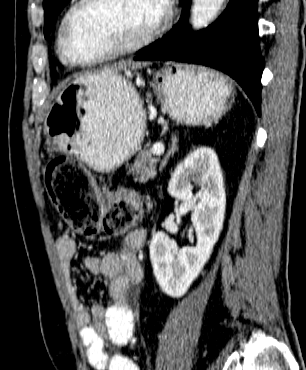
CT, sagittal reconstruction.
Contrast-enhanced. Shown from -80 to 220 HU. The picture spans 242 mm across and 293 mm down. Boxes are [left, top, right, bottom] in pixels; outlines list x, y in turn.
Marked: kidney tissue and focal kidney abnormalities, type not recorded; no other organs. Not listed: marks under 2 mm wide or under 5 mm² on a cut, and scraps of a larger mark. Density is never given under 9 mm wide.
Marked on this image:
The left renal parenchyma is at [147, 144, 227, 300].